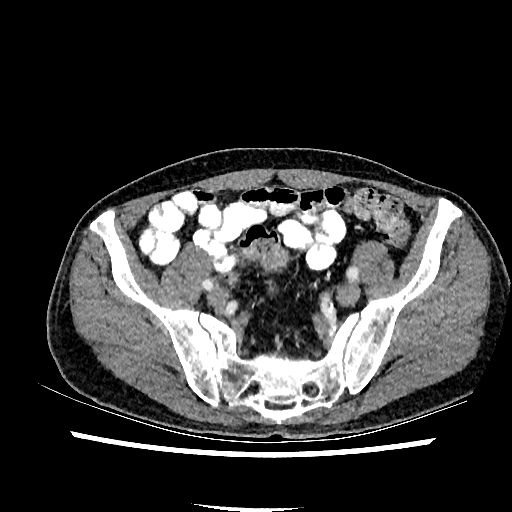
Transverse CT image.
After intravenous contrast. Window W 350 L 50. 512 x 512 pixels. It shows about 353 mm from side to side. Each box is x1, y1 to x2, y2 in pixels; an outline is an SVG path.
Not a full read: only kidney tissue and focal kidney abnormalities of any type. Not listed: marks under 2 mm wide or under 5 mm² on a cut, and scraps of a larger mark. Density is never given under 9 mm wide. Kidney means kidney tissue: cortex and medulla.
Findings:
This slice is about 11 cm below the level of the kidneys and shows no kidney.